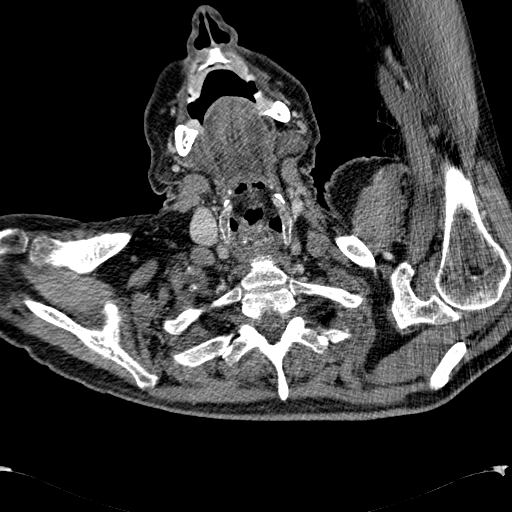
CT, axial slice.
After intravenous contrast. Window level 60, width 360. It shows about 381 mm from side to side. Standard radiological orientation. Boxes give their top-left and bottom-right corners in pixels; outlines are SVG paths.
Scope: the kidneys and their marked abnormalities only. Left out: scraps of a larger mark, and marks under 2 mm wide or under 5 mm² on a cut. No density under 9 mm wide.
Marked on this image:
This slice is about 26 cm above the level of the kidneys and shows no kidney.